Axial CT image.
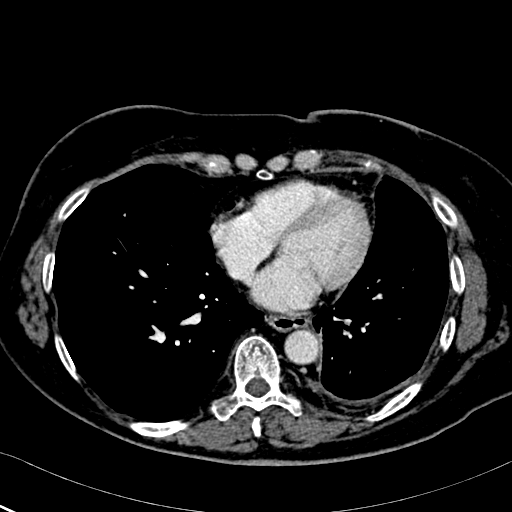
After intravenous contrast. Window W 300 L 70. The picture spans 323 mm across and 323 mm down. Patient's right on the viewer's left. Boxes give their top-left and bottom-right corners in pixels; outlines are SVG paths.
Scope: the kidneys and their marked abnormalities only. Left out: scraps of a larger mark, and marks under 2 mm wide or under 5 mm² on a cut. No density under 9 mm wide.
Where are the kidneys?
This slice is roughly 9 cm above the level of the kidneys and shows no kidney.
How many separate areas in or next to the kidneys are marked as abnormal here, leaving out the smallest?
None.